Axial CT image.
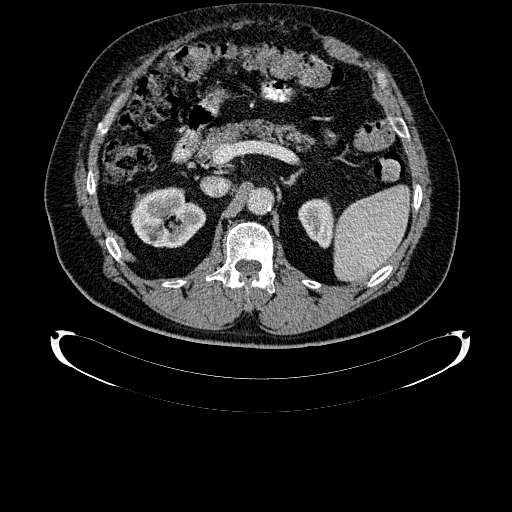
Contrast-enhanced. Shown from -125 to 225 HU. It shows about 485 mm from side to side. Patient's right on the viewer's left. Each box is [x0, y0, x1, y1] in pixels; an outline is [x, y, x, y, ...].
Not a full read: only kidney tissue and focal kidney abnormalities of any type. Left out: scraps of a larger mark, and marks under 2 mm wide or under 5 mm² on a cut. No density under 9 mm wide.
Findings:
Right kidney tissue: outline [169, 188, 184, 190, 185, 202, 187, 204, 196, 205, 203, 209, 206, 219, 203, 226, 184, 245, 172, 248, 166, 246, 156, 247, 151, 242, 157, 240, 157, 236, 153, 233, 148, 234, 147, 236, 150, 239, 150, 243, 146, 243, 141, 239, 132, 223, 132, 214, 137, 202, 141, 197, 157, 190], cut through its upper pole. The left renal parenchyma is at [297, 198, 336, 249]; the slice crosses its upper pole.
Focal abnormality of the right kidney, posterolateral part, 11 x 9 mm, at [146, 232, 158, 243].
No focal abnormality is marked in the left kidney on this image.